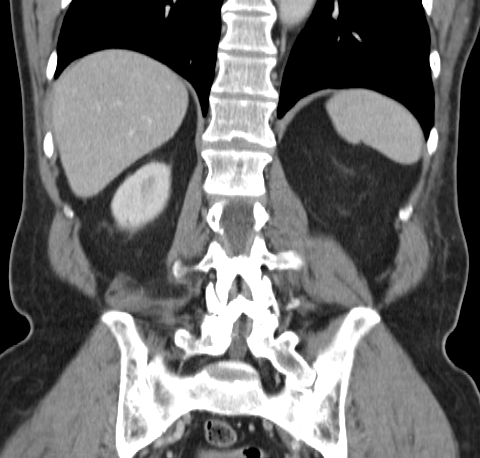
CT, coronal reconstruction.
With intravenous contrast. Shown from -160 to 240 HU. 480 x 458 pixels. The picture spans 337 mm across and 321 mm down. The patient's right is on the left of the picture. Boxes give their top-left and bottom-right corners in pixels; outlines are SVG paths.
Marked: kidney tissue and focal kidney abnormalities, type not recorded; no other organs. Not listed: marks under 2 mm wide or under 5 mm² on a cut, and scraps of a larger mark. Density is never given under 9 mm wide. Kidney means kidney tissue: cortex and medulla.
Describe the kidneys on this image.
Right kidney tissue: x1=110 y1=161 x2=173 y2=231. The left kidney is not seen on this cut.
The right kidney shows no marked abnormality here.